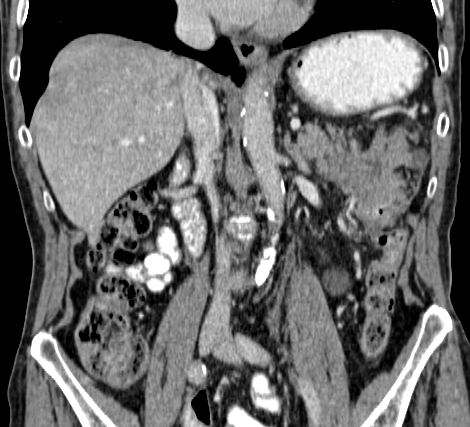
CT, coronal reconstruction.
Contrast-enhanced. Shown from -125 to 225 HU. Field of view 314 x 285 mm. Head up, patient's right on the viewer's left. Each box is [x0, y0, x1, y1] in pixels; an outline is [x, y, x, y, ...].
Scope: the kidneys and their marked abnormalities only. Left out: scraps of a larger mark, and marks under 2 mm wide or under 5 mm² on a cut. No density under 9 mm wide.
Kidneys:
The right kidney is not seen on this cut. On the left, this cut meets only the lesion; it joins the kidney tissue on other slices.
Lesion of the left kidney, 2.0 x 1.8 cm, outline [328, 269, 333, 269, 337, 272, 347, 272, 349, 276, 350, 283, 348, 286, 348, 289, 341, 296, 330, 296, 325, 290, 322, 283, 322, 276, 324, 272].